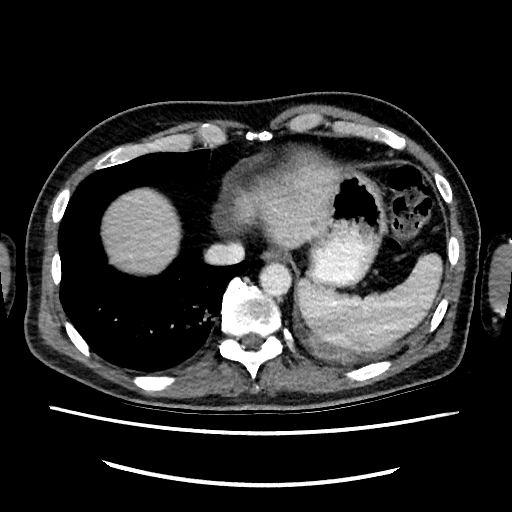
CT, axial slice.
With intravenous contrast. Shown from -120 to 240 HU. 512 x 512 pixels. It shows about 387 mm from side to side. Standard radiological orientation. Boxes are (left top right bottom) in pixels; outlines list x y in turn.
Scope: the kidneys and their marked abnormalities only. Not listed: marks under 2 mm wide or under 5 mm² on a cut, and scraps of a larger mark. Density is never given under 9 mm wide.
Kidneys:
No kidney is on this slice, which lies roughly 5 cm above the level of the kidney.